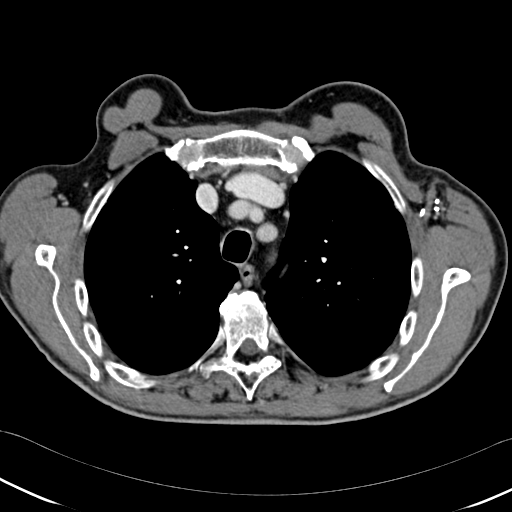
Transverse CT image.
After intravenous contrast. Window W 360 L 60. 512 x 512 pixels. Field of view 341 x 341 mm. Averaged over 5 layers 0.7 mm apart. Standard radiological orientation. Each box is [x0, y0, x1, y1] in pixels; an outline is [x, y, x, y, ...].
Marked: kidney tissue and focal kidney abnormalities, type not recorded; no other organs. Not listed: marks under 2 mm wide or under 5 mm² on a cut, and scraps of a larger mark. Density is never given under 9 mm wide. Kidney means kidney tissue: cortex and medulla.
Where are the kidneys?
The slice lies above the level of the kidneys, by about 19 cm; no kidney tissue is cut.
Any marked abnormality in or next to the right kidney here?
No.
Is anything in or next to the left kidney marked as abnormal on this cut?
No.